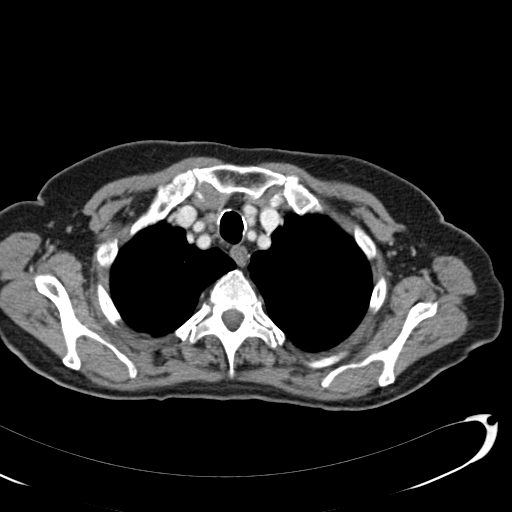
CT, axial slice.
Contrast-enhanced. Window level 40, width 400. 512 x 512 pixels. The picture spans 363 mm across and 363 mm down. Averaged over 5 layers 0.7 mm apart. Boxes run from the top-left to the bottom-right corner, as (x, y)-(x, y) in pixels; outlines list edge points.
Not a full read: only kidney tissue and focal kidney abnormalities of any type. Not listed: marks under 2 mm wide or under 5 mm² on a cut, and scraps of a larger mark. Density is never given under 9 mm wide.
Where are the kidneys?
The slice lies above the level of the kidneys, by about 23 cm; no kidney tissue is cut.
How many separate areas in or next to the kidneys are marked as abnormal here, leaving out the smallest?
None.